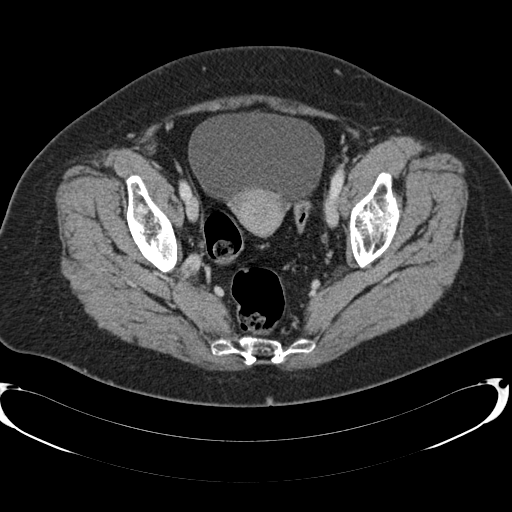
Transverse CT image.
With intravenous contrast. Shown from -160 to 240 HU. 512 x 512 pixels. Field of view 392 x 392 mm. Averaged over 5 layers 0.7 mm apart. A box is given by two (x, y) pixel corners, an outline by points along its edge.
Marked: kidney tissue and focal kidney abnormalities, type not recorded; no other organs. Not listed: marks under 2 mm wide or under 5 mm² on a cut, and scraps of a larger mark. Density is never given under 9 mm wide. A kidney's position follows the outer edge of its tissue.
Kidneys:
The slice lies below the level of the kidneys, by roughly 12 cm; no kidney tissue is cut.